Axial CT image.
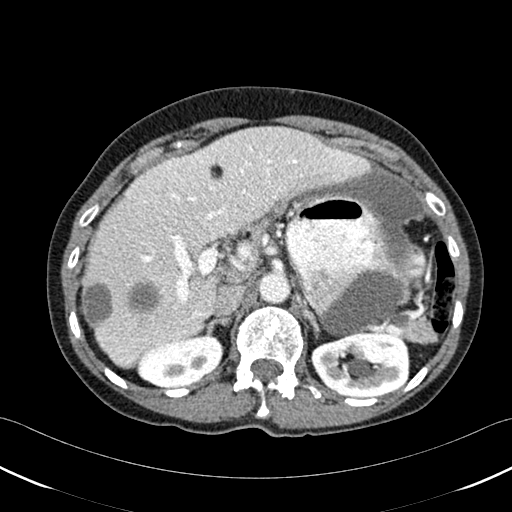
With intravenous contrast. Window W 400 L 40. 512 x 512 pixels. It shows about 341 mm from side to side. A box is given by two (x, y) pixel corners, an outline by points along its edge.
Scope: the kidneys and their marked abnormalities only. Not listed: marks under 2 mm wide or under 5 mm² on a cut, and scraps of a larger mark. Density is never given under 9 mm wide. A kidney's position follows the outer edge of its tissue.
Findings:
Right kidney tissue: (136, 334)-(225, 390); the slice crosses its upper third. Left kidney tissue: (309, 331)-(410, 399).
No focal abnormality is marked in either kidney on this image.